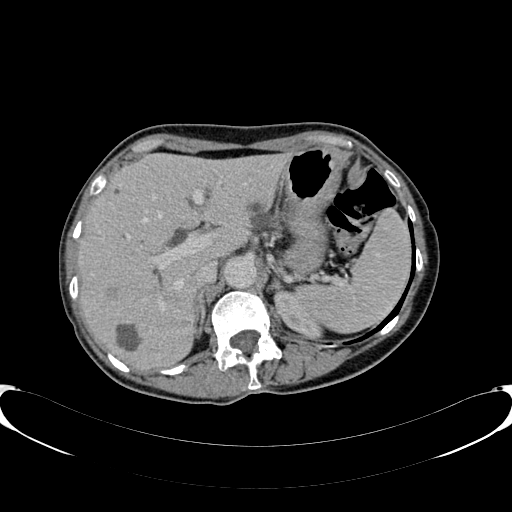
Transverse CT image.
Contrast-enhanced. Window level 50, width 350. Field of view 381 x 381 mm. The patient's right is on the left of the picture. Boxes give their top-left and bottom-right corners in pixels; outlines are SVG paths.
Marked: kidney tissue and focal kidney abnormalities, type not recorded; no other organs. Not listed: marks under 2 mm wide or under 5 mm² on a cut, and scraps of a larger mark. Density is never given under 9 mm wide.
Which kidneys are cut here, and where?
No right kidney on this image. Left kidney x1=273 y1=289 x2=325 y2=342, at the level of its upper pole.
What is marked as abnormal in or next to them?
No focal abnormality is marked in the left kidney on this image.